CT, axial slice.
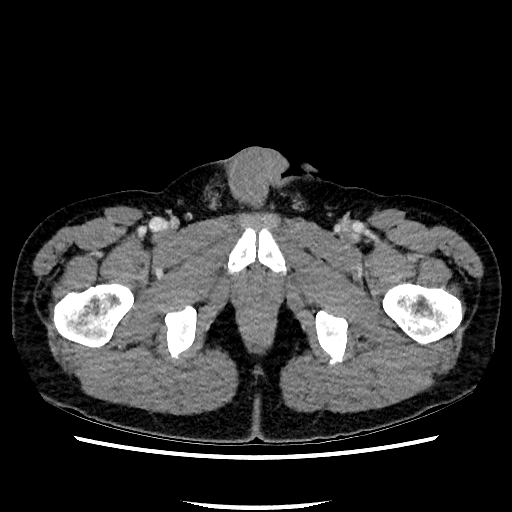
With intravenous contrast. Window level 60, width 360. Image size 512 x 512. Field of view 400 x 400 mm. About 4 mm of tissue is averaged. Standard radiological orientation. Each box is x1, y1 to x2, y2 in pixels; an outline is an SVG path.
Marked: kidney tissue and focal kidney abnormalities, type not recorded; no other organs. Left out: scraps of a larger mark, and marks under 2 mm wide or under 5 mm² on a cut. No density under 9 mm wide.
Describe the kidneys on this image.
The slice lies below the level of the kidneys, by about 23 cm; no kidney tissue is cut.